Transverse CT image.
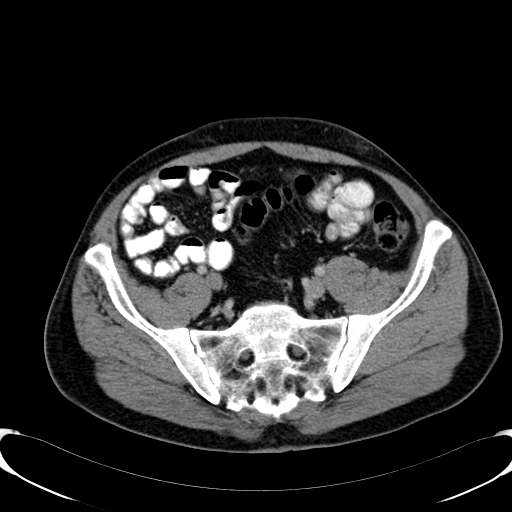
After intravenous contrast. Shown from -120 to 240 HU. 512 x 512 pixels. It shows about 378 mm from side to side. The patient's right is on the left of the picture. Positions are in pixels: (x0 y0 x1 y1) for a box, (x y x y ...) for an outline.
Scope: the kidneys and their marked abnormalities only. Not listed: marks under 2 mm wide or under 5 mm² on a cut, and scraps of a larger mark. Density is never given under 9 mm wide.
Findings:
No kidney is on this slice, which lies about 6 cm below the level of the kidney.